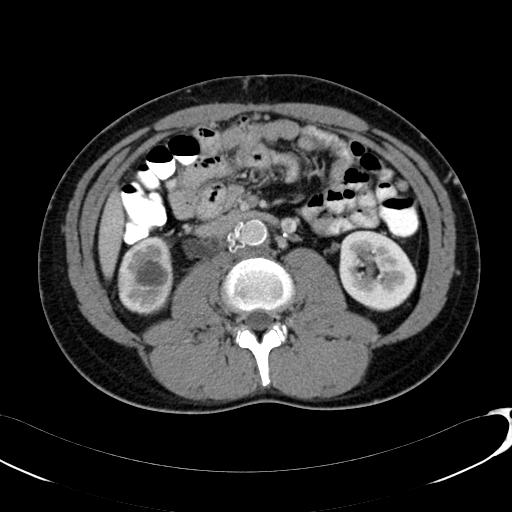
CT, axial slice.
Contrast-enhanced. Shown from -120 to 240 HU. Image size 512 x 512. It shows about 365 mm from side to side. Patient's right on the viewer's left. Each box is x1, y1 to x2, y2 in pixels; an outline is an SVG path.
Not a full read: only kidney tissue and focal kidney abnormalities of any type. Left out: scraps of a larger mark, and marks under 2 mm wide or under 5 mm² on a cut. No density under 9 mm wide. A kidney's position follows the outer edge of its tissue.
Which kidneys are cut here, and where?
Right kidney tissue: x1=116 y1=235 x2=174 y2=316. The left renal parenchyma is at x1=337 y1=229 x2=417 y2=312.
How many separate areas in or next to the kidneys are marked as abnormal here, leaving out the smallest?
None.
No focal lesion is recorded in either kidney on this cut.